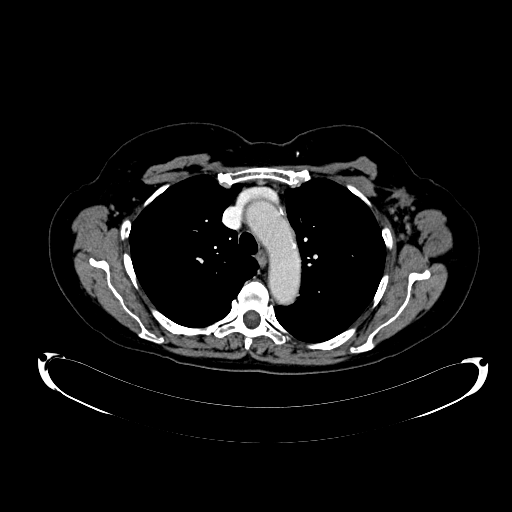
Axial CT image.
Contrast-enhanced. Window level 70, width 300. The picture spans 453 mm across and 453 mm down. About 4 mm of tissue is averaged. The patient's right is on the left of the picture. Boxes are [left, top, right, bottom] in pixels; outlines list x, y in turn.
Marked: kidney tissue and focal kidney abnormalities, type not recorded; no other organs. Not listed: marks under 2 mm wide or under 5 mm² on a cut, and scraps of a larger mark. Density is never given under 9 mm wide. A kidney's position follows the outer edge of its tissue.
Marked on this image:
No kidney is on this slice, which lies roughly 20 cm above the level of the kidneys.